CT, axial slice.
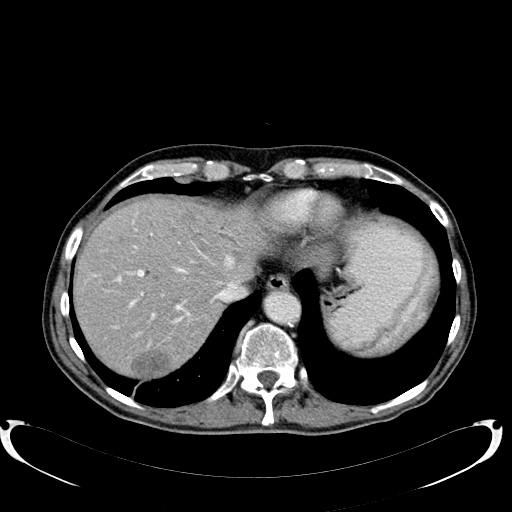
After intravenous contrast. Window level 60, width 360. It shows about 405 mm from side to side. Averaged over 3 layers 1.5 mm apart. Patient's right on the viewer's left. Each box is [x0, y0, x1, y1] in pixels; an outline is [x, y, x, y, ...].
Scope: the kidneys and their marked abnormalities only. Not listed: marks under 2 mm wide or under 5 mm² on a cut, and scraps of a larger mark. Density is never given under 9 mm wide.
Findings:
This slice is roughly 6 cm above the level of the kidney and shows no kidney.